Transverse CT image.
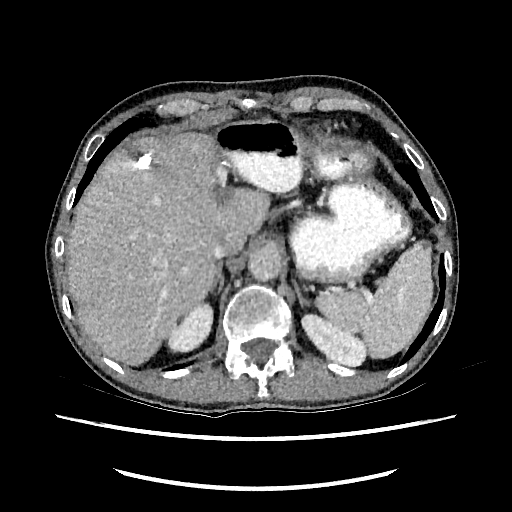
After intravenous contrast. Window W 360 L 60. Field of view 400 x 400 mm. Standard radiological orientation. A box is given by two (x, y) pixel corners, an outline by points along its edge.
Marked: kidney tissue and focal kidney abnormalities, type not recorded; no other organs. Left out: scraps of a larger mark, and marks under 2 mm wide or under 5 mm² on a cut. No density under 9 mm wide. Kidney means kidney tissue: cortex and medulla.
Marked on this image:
Right kidney tissue: (169, 304)-(215, 353); the slice crosses its upper third. The left renal parenchyma is at (300, 315)-(366, 369); the slice crosses its upper third.
No focal abnormality is marked in either kidney on this image.